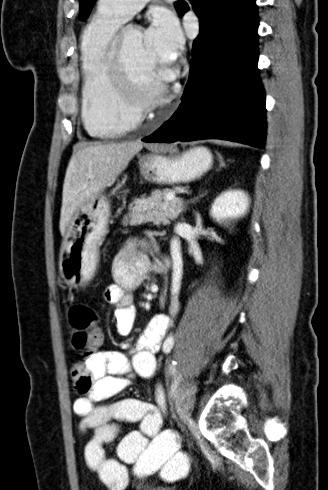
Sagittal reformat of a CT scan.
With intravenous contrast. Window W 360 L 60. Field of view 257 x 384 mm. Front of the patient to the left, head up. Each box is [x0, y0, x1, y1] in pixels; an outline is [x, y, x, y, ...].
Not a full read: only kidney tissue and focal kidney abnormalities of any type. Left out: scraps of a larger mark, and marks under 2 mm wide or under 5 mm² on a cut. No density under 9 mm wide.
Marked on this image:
The left renal parenchyma is at [209, 188, 249, 222].
The left kidney shows no marked abnormality here.